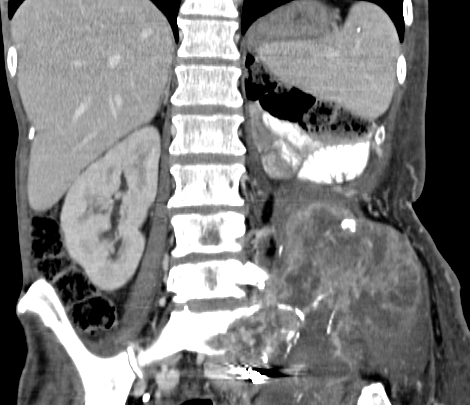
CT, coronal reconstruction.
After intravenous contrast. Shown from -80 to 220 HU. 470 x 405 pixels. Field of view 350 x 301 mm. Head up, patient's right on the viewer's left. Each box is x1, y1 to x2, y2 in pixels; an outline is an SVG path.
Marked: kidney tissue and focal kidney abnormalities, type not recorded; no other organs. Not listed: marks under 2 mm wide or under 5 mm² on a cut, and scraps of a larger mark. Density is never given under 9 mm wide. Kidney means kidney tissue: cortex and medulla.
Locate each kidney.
Right kidney tissue: outline M145 127H152L157 130L160 138L161 153L158 162V179L156 195L147 209L145 221L138 228L145 243L140 261L131 277L116 290H103L90 280L82 267L68 253L67 242L61 220L62 209L70 186L83 174L84 171L90 165L104 157L109 151L128 135L136 130Z. The left renal fossa holds no kidney.
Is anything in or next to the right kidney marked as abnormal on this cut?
No. No focal abnormality is marked in the right kidney on this image.
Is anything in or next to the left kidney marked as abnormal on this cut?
No.